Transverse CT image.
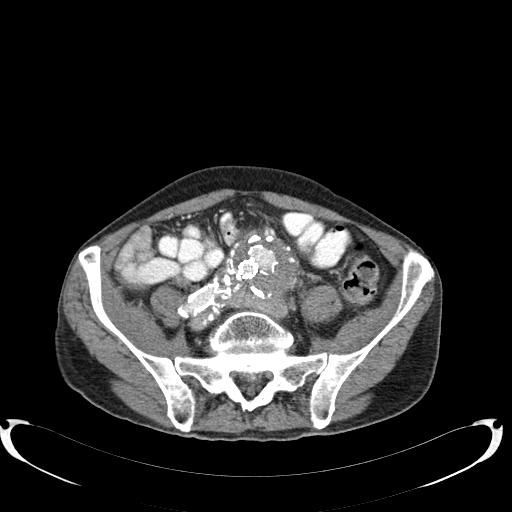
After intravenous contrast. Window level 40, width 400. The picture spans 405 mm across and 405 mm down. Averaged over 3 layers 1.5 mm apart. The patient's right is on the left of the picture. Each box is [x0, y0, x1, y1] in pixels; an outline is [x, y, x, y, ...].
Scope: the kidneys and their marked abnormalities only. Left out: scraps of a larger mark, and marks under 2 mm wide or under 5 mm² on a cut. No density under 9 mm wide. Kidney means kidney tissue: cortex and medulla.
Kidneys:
This slice is roughly 5 cm below the level of the kidney and shows no kidney.